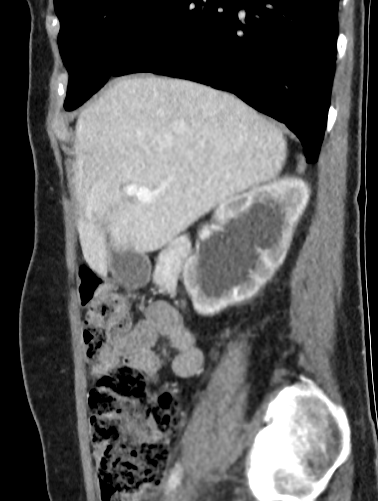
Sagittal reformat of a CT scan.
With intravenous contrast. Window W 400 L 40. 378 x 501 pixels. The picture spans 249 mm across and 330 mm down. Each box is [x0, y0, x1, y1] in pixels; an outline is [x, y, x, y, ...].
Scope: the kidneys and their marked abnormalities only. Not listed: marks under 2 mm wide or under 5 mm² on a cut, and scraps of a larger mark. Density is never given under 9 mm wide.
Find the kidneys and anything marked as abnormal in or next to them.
Right kidney tissue: outline [287, 177, 296, 177, 303, 179, 308, 185, 309, 197, 306, 209, 300, 217, 300, 221, 294, 229, 294, 236, 288, 251, 287, 258, 278, 269, 273, 278, 254, 299, 238, 305, 230, 306, 214, 315, 201, 315, 195, 310, 185, 286, 184, 272, 185, 265, 188, 259, 193, 254, 199, 254, 200, 268, 206, 277, 203, 284, 204, 289, 210, 295, 216, 295, 233, 287, 243, 280, 249, 273, 250, 269, 254, 267, 260, 256, 261, 251, 276, 241, 281, 236, 284, 229, 287, 226, 287, 222, 280, 206, 274, 202, 257, 203, 245, 214, 227, 222, 223, 226, 220, 225, 216, 217, 217, 209, 224, 200, 228, 198, 237, 195, 242, 195, 275, 180].
The right kidney shows no marked focal abnormality here.